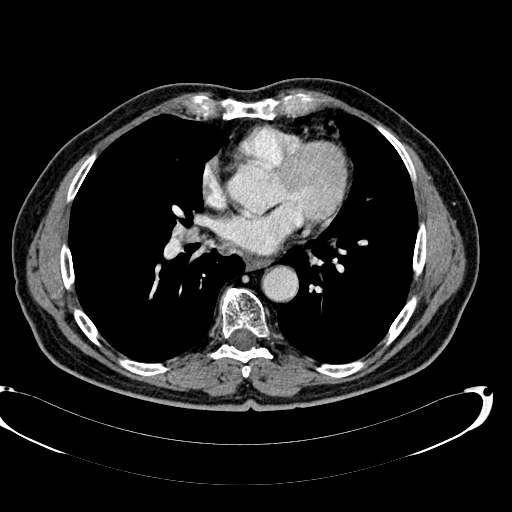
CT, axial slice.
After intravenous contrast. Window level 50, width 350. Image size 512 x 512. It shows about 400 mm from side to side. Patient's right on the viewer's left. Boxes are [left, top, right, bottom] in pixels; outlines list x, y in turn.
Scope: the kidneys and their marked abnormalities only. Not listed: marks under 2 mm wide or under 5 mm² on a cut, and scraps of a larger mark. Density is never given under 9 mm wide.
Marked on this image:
No kidney is on this slice, which lies about 13 cm above the level of the kidney.